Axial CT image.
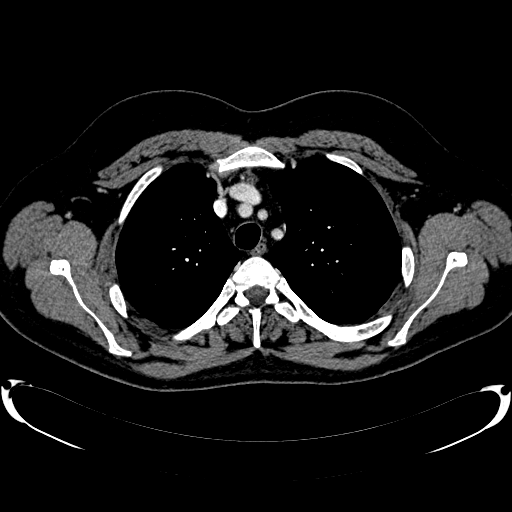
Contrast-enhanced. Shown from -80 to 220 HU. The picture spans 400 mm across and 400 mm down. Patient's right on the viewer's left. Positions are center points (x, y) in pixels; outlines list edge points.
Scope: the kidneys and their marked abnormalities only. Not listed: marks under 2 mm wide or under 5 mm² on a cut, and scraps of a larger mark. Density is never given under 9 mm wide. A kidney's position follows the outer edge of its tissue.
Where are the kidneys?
This slice is about 22 cm above the level of the kidneys and shows no kidney.
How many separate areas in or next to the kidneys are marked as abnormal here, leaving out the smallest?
None.